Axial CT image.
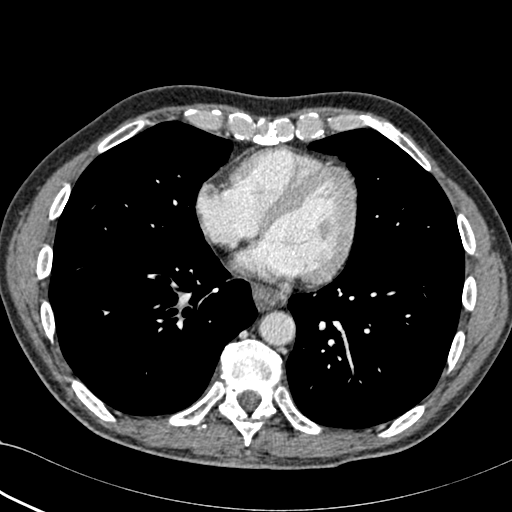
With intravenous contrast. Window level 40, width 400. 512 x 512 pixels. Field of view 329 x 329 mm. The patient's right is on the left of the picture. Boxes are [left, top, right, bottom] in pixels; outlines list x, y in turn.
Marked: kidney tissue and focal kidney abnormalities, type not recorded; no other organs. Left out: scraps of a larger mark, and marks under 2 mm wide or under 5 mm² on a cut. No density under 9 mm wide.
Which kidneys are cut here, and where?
No kidney is on this slice, which lies roughly 9 cm above the level of the kidney.
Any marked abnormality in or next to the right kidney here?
No.
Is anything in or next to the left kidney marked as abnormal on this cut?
No.